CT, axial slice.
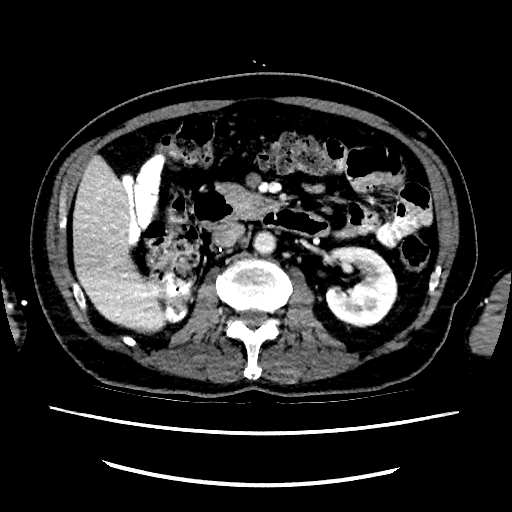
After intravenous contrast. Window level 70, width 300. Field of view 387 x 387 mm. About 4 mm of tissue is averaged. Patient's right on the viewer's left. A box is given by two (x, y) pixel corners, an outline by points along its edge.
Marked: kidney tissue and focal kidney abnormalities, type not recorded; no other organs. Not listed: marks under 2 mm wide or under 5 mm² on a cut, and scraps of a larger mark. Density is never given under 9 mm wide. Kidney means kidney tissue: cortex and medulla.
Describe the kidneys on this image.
There is no right kidney. Left kidney (323, 245)-(398, 327).
No focal abnormality is marked in the left kidney on this image.